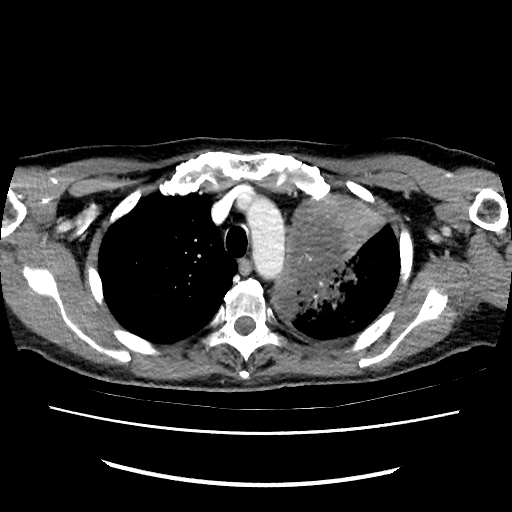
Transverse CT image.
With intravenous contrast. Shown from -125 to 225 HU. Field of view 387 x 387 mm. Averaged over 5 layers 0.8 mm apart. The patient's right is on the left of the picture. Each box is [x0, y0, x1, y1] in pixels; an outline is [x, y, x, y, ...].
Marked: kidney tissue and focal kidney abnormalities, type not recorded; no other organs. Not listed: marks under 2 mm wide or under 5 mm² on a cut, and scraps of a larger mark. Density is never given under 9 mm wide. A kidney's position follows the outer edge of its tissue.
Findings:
The slice lies above the level of the kidney, by roughly 22 cm; no kidney tissue is cut.